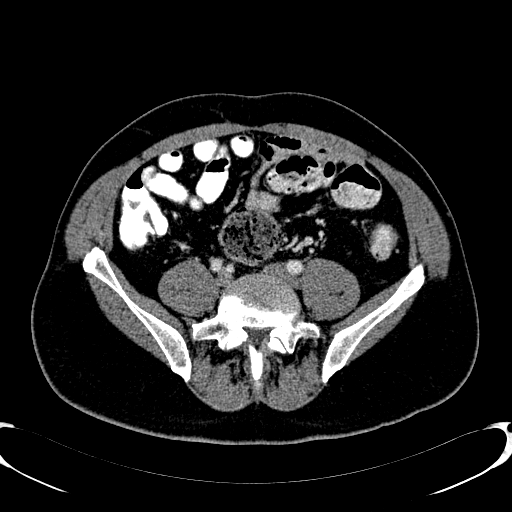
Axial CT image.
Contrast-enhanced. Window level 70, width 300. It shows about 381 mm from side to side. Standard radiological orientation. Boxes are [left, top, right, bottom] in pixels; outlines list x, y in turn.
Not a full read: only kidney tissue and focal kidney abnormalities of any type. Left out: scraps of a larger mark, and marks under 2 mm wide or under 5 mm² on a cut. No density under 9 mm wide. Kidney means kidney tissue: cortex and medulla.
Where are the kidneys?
This slice is about 7 cm below the level of the kidneys and shows no kidney.
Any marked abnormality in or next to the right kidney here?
No.
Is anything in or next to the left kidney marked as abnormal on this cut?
No.